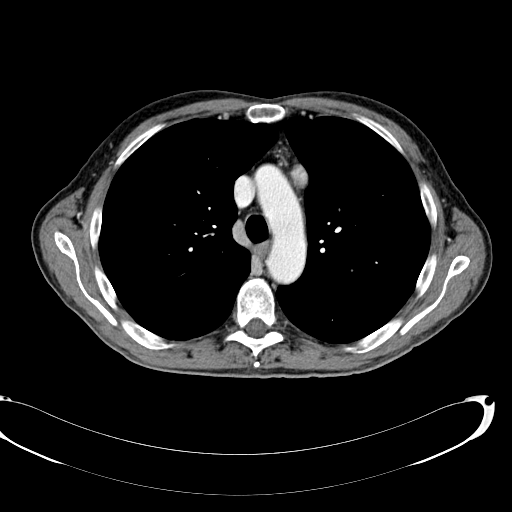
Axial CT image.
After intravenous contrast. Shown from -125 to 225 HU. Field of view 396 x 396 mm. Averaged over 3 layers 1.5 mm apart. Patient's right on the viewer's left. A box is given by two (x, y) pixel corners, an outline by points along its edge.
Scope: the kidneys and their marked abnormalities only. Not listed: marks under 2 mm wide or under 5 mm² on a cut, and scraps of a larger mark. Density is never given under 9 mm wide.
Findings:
The slice lies above the level of the kidney, by roughly 17 cm; no kidney tissue is cut.